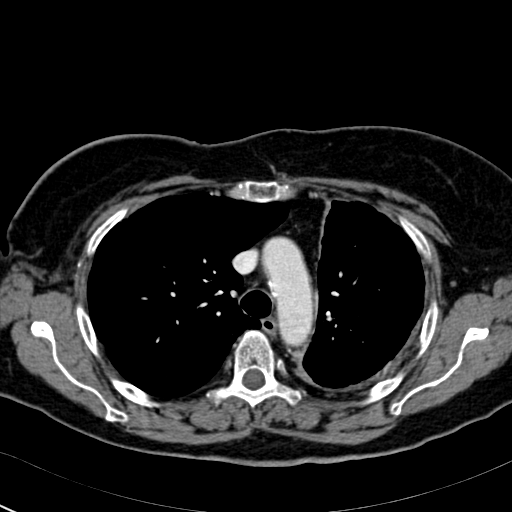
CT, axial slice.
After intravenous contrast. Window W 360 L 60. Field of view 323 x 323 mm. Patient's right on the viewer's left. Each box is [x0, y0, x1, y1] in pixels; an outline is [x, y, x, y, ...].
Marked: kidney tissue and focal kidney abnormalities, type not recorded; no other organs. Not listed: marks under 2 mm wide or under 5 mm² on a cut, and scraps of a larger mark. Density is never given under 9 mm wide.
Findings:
This slice is roughly 19 cm above the level of the kidneys and shows no kidney.